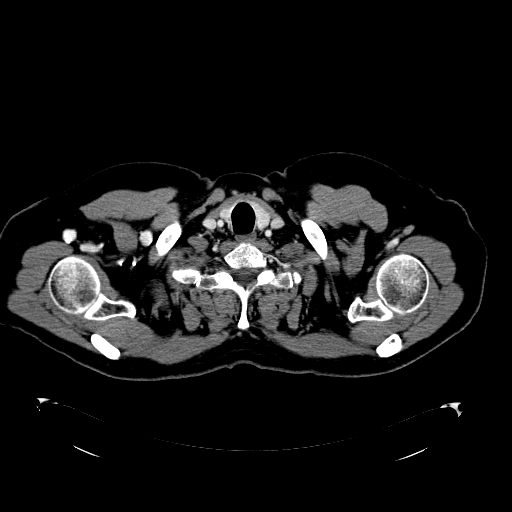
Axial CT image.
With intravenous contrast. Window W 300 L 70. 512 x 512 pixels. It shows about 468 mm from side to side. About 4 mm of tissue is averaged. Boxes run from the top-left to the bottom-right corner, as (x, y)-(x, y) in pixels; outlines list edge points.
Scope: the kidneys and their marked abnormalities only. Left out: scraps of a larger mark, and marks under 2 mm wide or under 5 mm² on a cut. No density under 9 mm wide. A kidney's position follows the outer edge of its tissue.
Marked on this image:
The slice lies above the level of the kidneys, by roughly 27 cm; no kidney tissue is cut.